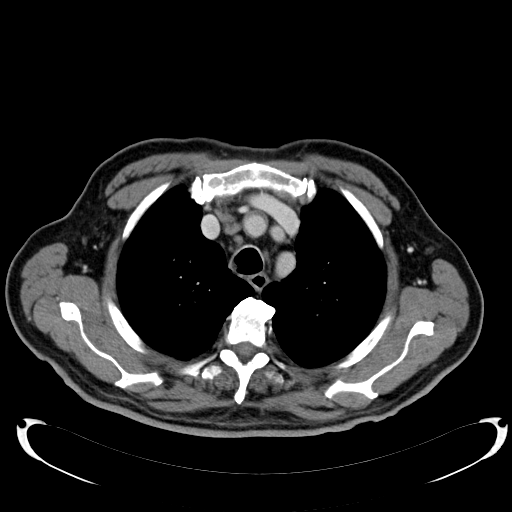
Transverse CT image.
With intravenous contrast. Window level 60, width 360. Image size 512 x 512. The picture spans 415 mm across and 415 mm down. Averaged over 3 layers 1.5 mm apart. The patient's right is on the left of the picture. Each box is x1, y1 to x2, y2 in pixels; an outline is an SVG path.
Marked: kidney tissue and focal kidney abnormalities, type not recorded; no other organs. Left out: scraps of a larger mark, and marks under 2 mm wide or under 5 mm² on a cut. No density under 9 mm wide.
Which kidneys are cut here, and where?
No kidney is on this slice, which lies about 26 cm above the level of the kidneys.
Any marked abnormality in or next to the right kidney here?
No.
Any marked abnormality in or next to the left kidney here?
No.